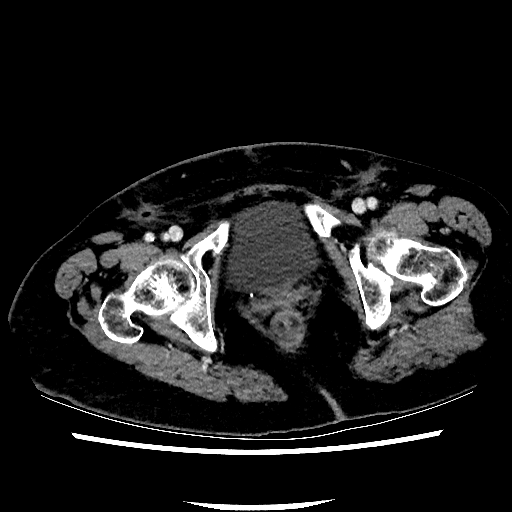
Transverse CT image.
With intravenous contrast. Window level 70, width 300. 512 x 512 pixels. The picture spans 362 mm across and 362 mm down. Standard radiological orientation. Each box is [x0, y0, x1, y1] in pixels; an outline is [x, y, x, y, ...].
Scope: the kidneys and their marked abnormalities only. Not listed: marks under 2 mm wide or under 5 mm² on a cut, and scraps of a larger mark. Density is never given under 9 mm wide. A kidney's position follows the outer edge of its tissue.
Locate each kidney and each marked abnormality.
No kidney is on this slice, which lies about 17 cm below the level of the kidneys.